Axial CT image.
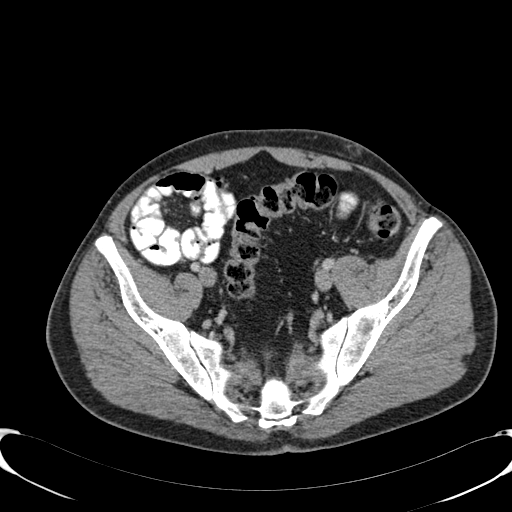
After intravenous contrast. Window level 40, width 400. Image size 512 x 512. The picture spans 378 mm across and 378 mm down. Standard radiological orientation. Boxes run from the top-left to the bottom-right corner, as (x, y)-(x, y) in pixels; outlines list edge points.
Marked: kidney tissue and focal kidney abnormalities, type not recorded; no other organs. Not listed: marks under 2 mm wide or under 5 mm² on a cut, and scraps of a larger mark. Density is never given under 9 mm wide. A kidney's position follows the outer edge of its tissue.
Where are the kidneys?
This slice is roughly 8 cm below the level of the kidney and shows no kidney.
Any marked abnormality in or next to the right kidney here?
No.
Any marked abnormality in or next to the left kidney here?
No.